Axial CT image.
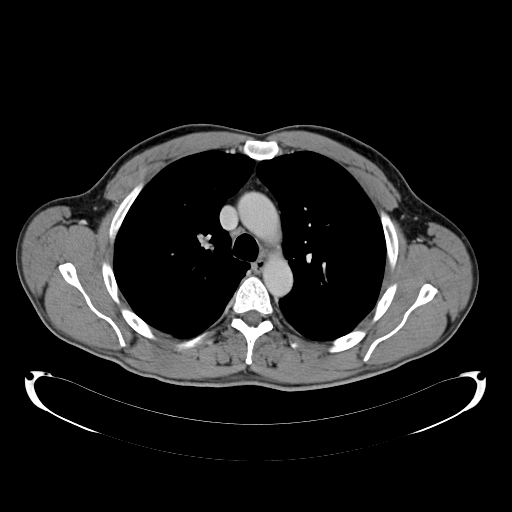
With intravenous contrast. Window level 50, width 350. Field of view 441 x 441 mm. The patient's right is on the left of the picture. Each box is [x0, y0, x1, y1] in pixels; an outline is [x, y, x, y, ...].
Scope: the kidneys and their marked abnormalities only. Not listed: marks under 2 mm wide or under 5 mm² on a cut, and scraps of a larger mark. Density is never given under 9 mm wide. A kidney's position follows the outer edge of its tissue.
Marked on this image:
No kidney is on this slice, which lies about 21 cm above the level of the kidneys.